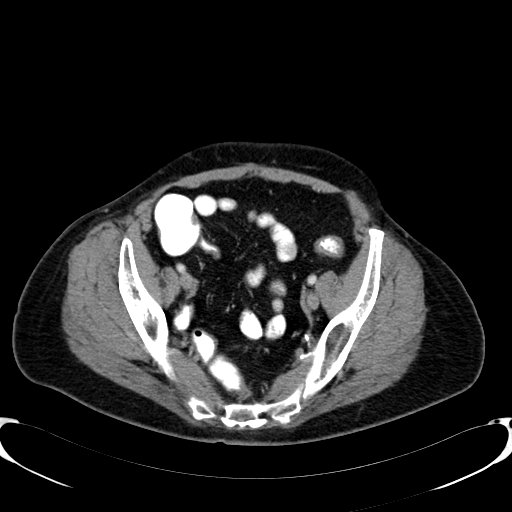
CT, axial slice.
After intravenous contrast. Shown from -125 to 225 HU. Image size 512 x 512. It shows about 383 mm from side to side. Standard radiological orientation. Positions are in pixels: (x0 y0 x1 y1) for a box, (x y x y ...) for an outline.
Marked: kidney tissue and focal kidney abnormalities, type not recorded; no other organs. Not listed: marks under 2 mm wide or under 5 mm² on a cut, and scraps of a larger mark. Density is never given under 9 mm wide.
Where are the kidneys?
The slice lies below the level of the kidneys, by about 10 cm; no kidney tissue is cut.
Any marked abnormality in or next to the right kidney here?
No.
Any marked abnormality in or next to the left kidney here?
No.